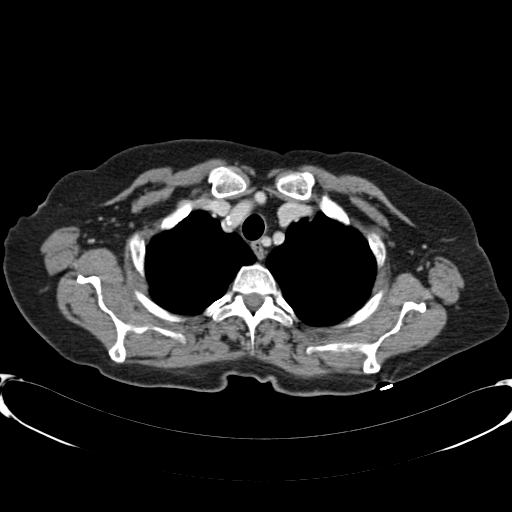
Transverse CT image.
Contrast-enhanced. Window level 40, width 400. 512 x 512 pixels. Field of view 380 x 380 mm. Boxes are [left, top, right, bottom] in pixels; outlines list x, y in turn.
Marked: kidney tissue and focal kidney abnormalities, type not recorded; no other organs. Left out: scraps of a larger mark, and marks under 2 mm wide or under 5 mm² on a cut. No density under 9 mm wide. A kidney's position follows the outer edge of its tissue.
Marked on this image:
The slice lies above the level of the kidney, by about 27 cm; no kidney tissue is cut.